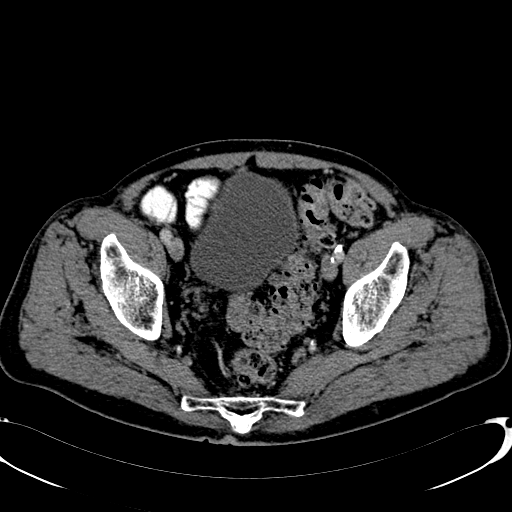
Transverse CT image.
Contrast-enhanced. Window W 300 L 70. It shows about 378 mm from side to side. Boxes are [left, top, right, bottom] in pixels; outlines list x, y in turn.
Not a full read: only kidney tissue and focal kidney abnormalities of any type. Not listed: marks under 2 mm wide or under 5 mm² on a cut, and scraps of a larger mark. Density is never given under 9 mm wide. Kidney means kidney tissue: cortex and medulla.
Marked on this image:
The slice lies below the level of the kidneys, by about 10 cm; no kidney tissue is cut.